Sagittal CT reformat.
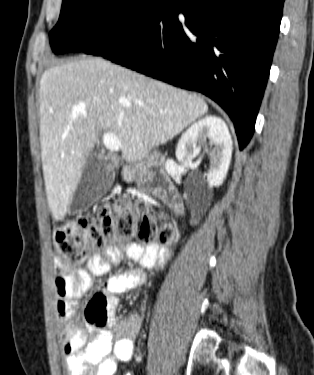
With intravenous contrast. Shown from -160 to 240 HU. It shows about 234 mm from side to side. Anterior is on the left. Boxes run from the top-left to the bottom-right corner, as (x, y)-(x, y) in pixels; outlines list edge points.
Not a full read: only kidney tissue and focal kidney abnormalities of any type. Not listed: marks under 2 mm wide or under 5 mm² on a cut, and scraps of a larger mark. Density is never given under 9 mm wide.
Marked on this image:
Right kidney tissue: outline (207, 115) (217, 115) (221, 117) (225, 121) (230, 131) (231, 138) (233, 140) (233, 153) (231, 155) (229, 169) (223, 181) (217, 187) (210, 187) (208, 179) (210, 166) (209, 150) (213, 148) (213, 147) (209, 145) (208, 142) (207, 143) (207, 145) (197, 145) (194, 147) (193, 148) (197, 149) (198, 153) (192, 159) (192, 161) (188, 163) (178, 161) (176, 157) (176, 148) (178, 146) (179, 139) (183, 133) (192, 125) (200, 121) (203, 117).
No focal abnormality is marked in the right kidney on this image.